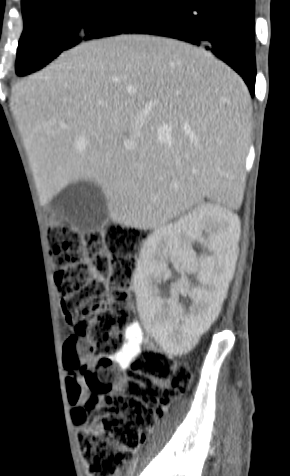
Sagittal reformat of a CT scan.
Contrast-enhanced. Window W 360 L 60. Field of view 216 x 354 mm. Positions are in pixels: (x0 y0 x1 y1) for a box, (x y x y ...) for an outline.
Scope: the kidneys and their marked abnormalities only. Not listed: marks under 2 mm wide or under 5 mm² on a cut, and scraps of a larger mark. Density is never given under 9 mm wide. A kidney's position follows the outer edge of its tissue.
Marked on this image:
Right kidney (131 200 243 357).
The right kidney shows no marked lesion here.